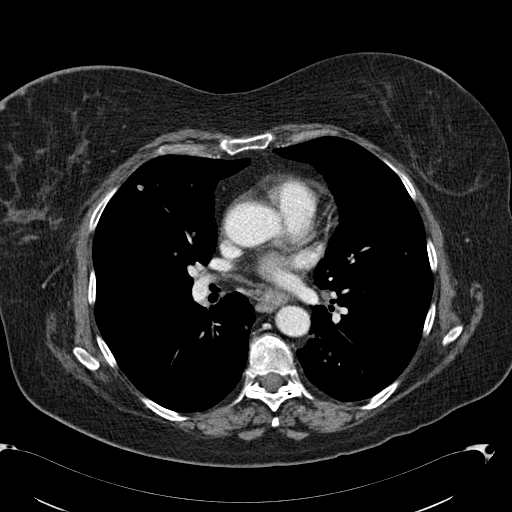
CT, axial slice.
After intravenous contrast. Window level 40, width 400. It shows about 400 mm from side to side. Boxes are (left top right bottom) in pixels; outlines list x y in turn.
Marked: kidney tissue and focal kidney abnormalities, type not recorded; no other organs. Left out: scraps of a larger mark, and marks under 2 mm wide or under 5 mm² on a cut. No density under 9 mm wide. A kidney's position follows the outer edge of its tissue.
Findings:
No kidney is on this slice, which lies roughly 10 cm above the level of the kidneys.